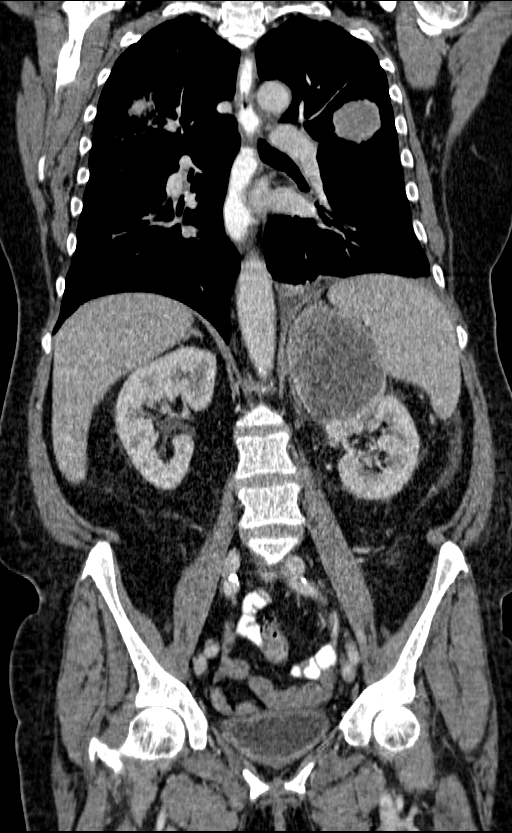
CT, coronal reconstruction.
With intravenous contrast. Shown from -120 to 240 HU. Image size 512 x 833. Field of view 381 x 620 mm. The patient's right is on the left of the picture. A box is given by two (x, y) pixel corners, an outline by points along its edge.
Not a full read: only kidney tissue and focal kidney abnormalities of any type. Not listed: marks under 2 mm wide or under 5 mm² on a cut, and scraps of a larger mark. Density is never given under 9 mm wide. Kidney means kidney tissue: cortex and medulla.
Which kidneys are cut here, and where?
Right kidney tissue: outline (181, 347) (186, 349) (199, 349) (201, 351) (207, 351) (209, 353) (212, 353) (216, 357) (217, 369) (214, 382) (214, 393) (212, 395) (210, 405) (207, 409) (203, 411) (194, 411) (187, 405) (185, 405) (183, 399) (179, 396) (166, 397) (157, 403) (149, 403) (148, 401) (142, 407) (142, 408) (145, 411) (146, 418) (152, 420) (153, 430) (156, 435) (156, 450) (166, 464) (167, 464) (175, 454) (173, 440) (178, 435) (188, 435) (194, 444) (194, 451) (192, 453) (191, 461) (189, 463) (189, 470) (185, 475) (184, 479) (176, 488) (173, 488) (171, 490) (161, 490) (150, 484) (134, 467) (118, 435) (114, 412) (116, 410) (117, 399) (121, 392) (121, 389) (132, 373) (134, 373) (137, 369) (140, 369) (145, 365) (149, 365) (153, 361) (157, 361) (161, 357) (165, 357) (169, 353) (173, 353). Left kidney tissue: outline (378, 396) (393, 397) (397, 399) (410, 414) (411, 418) (414, 421) (415, 428) (419, 436) (418, 464) (410, 480) (390, 500) (362, 500) (354, 496) (344, 487) (340, 478) (339, 460) (341, 456) (345, 454) (345, 452) (349, 452) (355, 454) (356, 458) (362, 463) (367, 461) (370, 464) (370, 467) (366, 469) (368, 472) (374, 472) (376, 474) (381, 472) (383, 468) (387, 466) (387, 455) (385, 452) (379, 449) (378, 440) (380, 437) (390, 432) (391, 426) (385, 421) (384, 421) (378, 427) (370, 431) (351, 433) (343, 443) (336, 447) (332, 447) (329, 443) (327, 435) (325, 433) (326, 428) (331, 423) (343, 421) (359, 413) (369, 405) (375, 397).
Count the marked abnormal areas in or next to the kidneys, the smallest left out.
One.
- Mass next to the left kidney, 90 x 68 mm, outline (321, 302) (325, 304) (329, 304) (344, 312) (355, 319) (361, 325) (367, 333) (368, 338) (376, 354) (379, 357) (382, 371) (380, 393) (370, 402) (363, 411) (349, 419) (346, 419) (344, 421) (338, 421) (336, 423) (320, 423) (316, 421) (309, 411) (310, 410) (308, 408) (297, 395) (289, 363) (287, 339) (290, 334) (292, 325) (298, 319) (304, 311) (304, 309) (314, 304) (319, 304); more likely adrenal than renal; average density 30 HU, darker than the nearby kidney tissue (about 100 HU).